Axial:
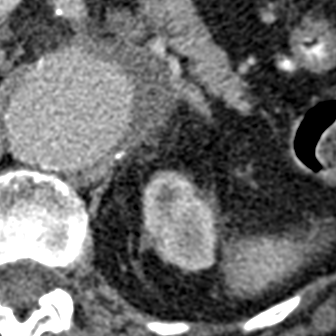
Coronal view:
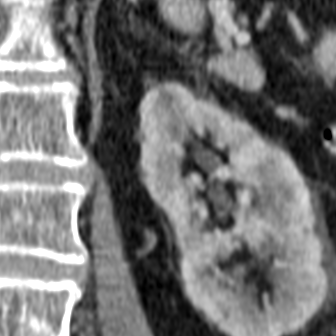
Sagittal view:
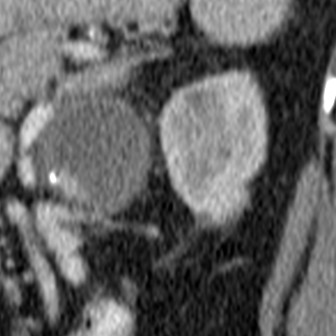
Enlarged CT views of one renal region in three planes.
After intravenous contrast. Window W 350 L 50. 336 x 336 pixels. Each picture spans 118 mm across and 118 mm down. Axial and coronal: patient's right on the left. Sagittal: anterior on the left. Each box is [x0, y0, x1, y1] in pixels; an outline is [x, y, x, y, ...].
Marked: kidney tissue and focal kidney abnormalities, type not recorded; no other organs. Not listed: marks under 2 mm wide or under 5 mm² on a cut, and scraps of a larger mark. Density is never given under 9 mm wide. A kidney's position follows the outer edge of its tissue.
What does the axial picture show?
Left kidney [140, 168, 219, 272]; the slice crosses its upper pole.
Lesion of the left kidney, anterior part, 8 by 8 mm, at [155, 181, 181, 207].
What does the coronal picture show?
Left kidney tissue: outline [164, 82, 184, 83, 193, 91, 200, 93, 207, 99, 213, 100, 232, 116, 241, 118, 271, 142, 280, 144, 292, 158, 299, 171, 303, 174, 311, 201, 314, 205, 314, 233, 321, 250, 322, 271, 327, 281, 326, 298, 318, 313, 312, 318, 303, 331, 298, 331, 290, 335, 226, 335, 200, 313, 187, 296, 180, 279, 180, 254, 174, 231, 166, 214, 154, 201, 154, 197, 148, 192, 143, 178, 141, 163, 144, 135, 140, 127, 140, 107, 148, 86, 152, 83].
- Left renal lesion, at [134, 129, 147, 145]; under 5 mm on this cut.
- Left renal lesion, upper pole, at [155, 89, 180, 103].
- The left kidney has a lesion of 6 by 5 mm, medial part, at [195, 265, 217, 282].
- Lesion of the left kidney, lateral part, 8 by 5 mm, at [311, 214, 329, 239].
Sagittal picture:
The left renal parenchyma is at [157, 64, 269, 228].
Left renal lesion, anterior upper pole, at [182, 89, 208, 102].
Axial [155, 181, 181, 207], coronal [155, 89, 180, 103] and sagittal [182, 89, 208, 102] show the same lesion: left kidney, anteromedial upper pole, 8 by 8 mm on the axial cut.